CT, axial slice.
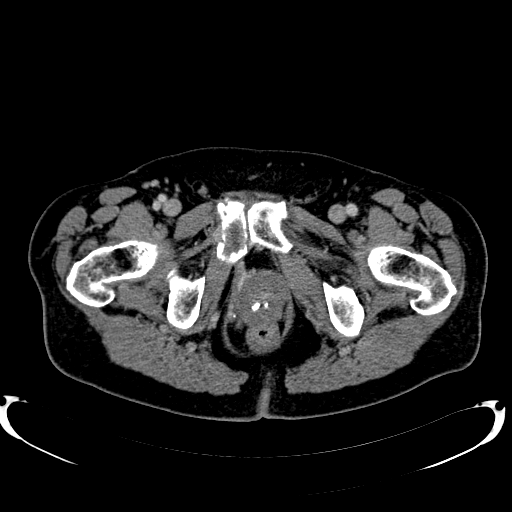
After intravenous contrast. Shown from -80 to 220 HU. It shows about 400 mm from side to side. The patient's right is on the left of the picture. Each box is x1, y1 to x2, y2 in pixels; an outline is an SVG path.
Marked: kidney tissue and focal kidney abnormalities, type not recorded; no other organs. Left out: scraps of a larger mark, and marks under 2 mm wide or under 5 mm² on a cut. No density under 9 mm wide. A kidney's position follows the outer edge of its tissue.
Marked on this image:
This slice is about 19 cm below the level of the kidneys and shows no kidney.